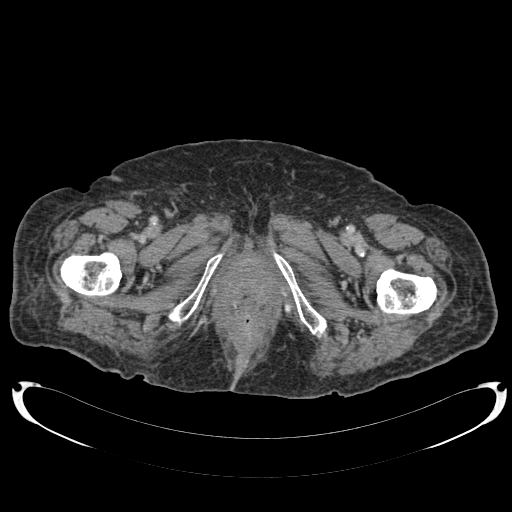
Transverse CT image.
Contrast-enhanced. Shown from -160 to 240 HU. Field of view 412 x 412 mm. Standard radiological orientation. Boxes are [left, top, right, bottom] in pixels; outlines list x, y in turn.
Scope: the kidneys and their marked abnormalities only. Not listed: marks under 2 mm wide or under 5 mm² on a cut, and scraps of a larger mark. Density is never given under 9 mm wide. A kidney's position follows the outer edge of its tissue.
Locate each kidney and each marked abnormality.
This slice is roughly 21 cm below the level of the kidneys and shows no kidney.